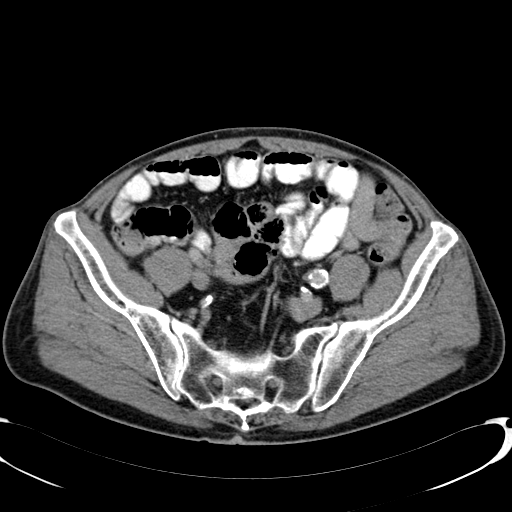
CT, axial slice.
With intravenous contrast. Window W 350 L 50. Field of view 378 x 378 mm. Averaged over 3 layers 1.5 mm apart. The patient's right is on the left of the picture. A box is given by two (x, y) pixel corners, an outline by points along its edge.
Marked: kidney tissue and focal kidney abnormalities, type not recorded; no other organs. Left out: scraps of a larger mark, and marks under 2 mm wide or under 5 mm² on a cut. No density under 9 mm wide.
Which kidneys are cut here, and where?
This slice is roughly 6 cm below the level of the kidneys and shows no kidney.
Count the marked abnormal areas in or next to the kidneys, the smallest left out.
None.